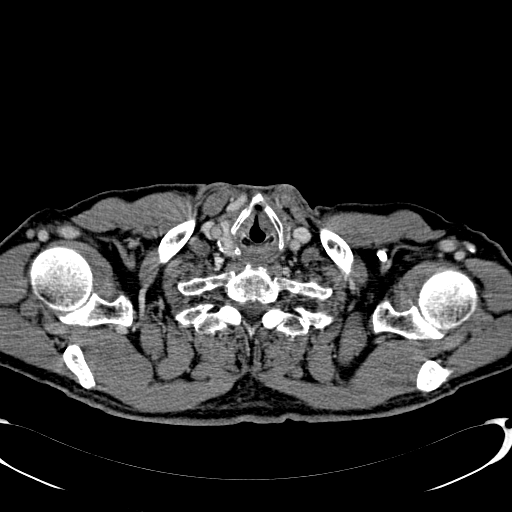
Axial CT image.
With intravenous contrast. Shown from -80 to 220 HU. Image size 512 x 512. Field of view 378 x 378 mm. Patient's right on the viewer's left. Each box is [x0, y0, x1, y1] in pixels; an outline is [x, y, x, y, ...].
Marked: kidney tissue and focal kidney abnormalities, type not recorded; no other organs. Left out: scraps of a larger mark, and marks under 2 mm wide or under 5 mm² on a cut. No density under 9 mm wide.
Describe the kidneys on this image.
No kidney is on this slice, which lies roughly 31 cm above the level of the kidneys.